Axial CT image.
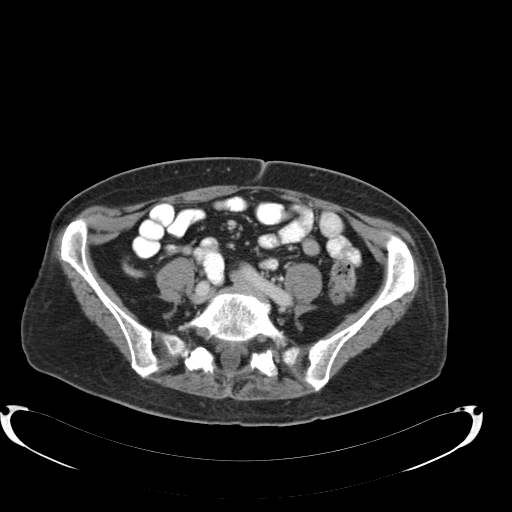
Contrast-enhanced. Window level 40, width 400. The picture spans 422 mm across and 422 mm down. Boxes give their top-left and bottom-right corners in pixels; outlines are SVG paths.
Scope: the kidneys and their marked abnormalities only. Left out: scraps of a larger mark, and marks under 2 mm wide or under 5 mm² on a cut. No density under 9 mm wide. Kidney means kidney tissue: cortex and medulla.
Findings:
The slice lies below the level of the kidneys, by about 6 cm; no kidney tissue is cut.